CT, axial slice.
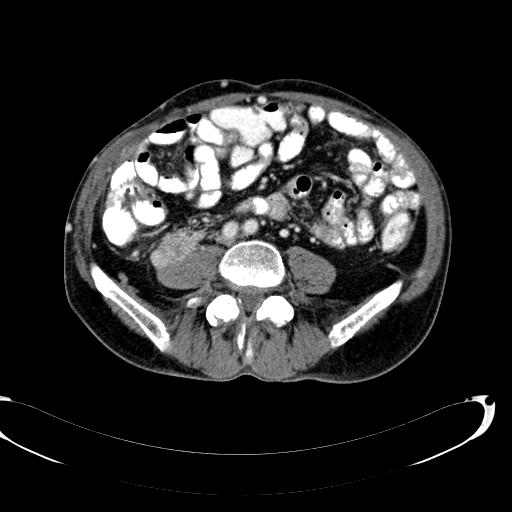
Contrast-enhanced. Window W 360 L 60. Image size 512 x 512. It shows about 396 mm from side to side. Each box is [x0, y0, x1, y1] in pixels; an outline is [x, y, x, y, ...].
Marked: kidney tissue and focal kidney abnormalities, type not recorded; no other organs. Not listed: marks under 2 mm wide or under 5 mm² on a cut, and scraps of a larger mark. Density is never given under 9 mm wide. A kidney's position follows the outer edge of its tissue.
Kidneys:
The slice lies below the level of the kidney, by less than 3 cm; no kidney tissue is cut.